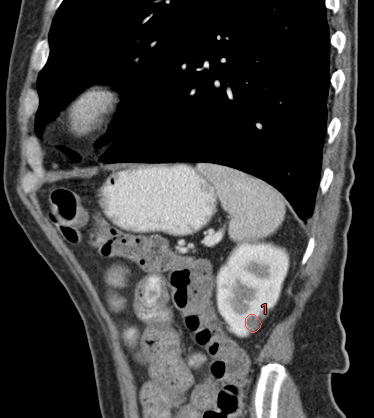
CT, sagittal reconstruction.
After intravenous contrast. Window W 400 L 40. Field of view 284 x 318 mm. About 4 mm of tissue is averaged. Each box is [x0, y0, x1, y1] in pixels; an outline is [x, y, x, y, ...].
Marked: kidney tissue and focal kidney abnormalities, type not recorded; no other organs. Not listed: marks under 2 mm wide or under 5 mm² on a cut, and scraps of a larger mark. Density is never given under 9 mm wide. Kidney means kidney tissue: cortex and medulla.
Left kidney tissue: outline [245, 244, 269, 244, 282, 249, 286, 252, 289, 258, 289, 267, 277, 303, 271, 310, 264, 310, 259, 314, 259, 315, 263, 317, 261, 322, 253, 316, 249, 317, 247, 319, 247, 325, 250, 328, 250, 333, 245, 337, 239, 337, 231, 331, 228, 324, 224, 320, 219, 311, 216, 298, 216, 279, 219, 271, 227, 262, 231, 254, 234, 252, 234, 250, 239, 245].
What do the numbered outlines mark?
1. Abnormality of the left kidney, posterior lower pole, 12 x 10 mm, mean about 40 HU, darker than the nearby kidney tissue (about 155 HU).
Marked but not outlined on the picture:
Abnormality of the left kidney, at [220, 284, 227, 289]; under 5 mm on this cut.
7 x 4 mm abnormality of the left kidney, posterior lower pole, at [258, 309, 269, 318].